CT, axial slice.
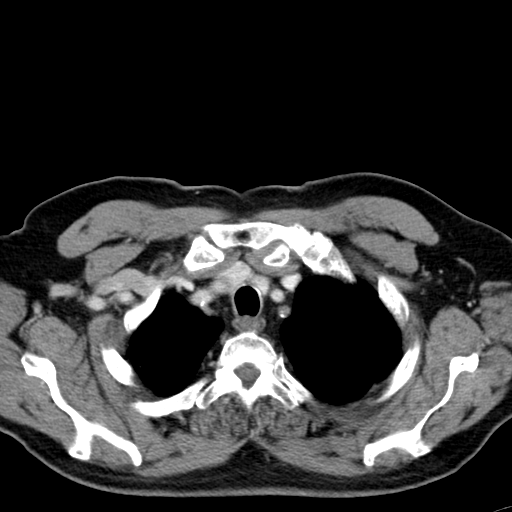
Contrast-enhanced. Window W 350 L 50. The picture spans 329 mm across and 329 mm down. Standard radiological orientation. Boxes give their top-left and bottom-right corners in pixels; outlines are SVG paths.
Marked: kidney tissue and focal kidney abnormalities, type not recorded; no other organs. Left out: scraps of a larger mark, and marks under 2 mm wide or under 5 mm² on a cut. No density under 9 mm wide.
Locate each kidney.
This slice is about 20 cm above the level of the kidneys and shows no kidney.
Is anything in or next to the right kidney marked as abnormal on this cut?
No.
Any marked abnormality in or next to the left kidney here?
No.